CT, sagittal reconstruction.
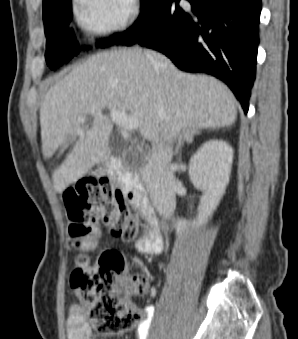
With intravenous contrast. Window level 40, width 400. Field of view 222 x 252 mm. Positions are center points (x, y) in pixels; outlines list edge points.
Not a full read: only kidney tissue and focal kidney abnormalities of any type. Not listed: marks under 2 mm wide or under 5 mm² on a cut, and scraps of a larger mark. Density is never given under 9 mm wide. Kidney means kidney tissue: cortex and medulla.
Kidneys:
Right kidney tissue: outline (206, 141) (226, 141) (233, 151) (231, 177) (227, 187) (224, 189) (226, 193) (217, 203) (215, 211) (209, 215) (209, 221) (205, 226) (202, 228) (187, 228) (185, 230) (176, 230) (175, 220) (188, 220) (188, 222) (190, 224) (192, 220) (199, 215) (202, 193) (198, 188) (193, 185) (192, 179) (190, 177) (190, 171) (188, 169) (189, 163) (192, 160) (192, 156).
No focal abnormality is marked in the right kidney on this image.